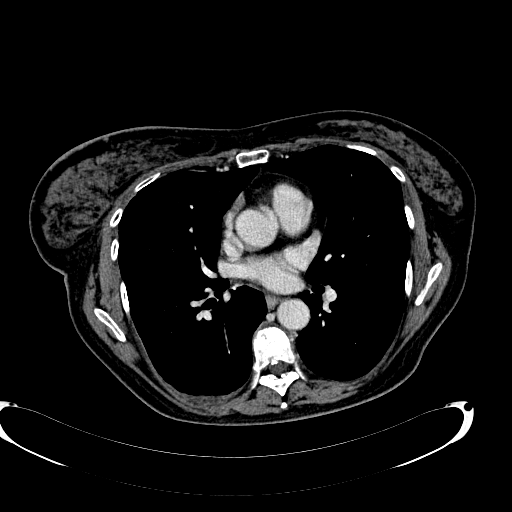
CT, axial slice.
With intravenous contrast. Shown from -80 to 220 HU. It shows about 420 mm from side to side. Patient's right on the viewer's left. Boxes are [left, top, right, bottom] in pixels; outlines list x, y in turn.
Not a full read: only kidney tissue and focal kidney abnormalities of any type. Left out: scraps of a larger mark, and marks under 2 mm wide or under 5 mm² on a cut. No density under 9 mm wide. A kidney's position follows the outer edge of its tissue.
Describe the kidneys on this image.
This slice is roughly 12 cm above the level of the kidneys and shows no kidney.